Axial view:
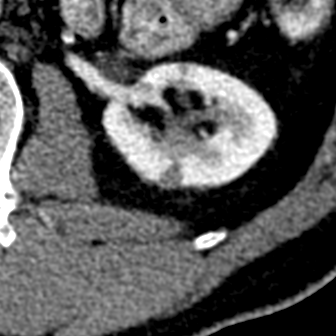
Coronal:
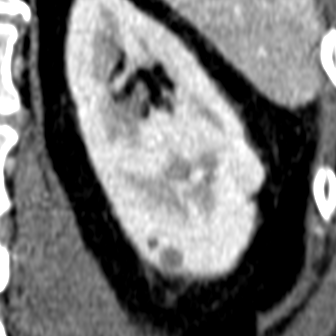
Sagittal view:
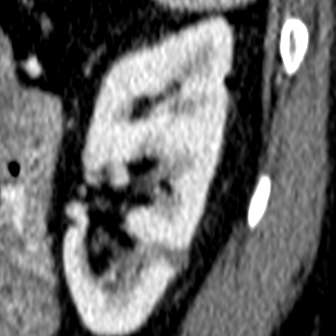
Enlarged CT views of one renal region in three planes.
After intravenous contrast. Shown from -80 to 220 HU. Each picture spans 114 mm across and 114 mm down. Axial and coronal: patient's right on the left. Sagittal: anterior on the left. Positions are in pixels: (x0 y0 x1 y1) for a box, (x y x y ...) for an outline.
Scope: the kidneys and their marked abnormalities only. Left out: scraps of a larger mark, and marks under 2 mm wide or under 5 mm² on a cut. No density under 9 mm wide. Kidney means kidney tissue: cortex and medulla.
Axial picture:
Left kidney tissue: outline (170 62 181 64 179 69 184 73 188 71 186 64 196 64 205 68 221 70 225 75 230 75 241 80 245 86 249 86 255 90 259 96 266 101 275 117 277 134 273 138 270 148 266 152 266 156 263 157 256 166 245 171 241 177 231 180 229 184 223 186 181 186 183 174 179 168 180 165 178 162 169 166 159 179 148 179 144 177 140 171 134 170 130 166 130 161 126 159 123 154 114 147 114 143 108 139 103 123 103 116 105 114 106 106 114 99 122 102 129 102 124 105 131 106 135 116 138 117 141 122 147 124 151 130 159 133 167 133 176 139 187 139 193 135 210 133 214 129 214 118 208 114 208 110 203 101 199 99 193 91 179 90 177 88 163 88 159 92 154 92 142 86 143 78 146 77 153 68 157 68), at the level of its lower pole.
The left kidney has a focal lesion of 10 by 7 mm, posteromedial part, at (155 160 185 188). Left renal focal lesion, at (177 62 190 75); smaller than 5 mm in this plane.
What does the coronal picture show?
Left kidney tissue: outline (76 0 130 0 140 10 149 13 154 20 159 21 169 29 188 48 240 119 244 133 259 155 260 162 264 168 264 180 256 198 258 211 256 231 238 263 225 275 218 277 186 277 181 275 178 269 183 262 183 255 180 251 172 248 162 254 161 261 164 266 160 269 153 266 135 248 134 244 124 232 123 226 116 217 89 161 86 146 78 126 75 102 69 90 67 76 68 31 70 15).
Focal lesion of the left kidney, at (146 236 159 248); under 5 mm on this cut. 8 by 8 mm focal lesion of the left kidney, lower pole, at (158 245 186 272).
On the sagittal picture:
Left kidney tissue: outline (211 17 224 19 231 27 233 31 233 59 230 73 226 79 228 103 222 150 218 155 213 178 209 182 206 192 204 213 200 217 195 235 191 239 188 249 177 248 171 250 166 247 163 250 164 258 170 267 176 269 176 273 171 279 166 289 166 293 160 298 159 302 139 329 126 335 96 335 90 332 83 318 80 316 75 298 71 293 68 284 68 277 62 259 64 238 71 228 76 225 84 225 86 228 84 236 88 251 88 261 91 270 103 285 116 285 134 274 135 265 138 262 138 258 131 253 133 249 133 237 126 230 126 217 135 207 147 205 155 194 168 186 168 177 166 173 160 169 158 160 155 157 142 158 137 162 109 162 97 172 88 172 86 170 85 151 91 119 95 115 97 93 110 67 120 57 137 48 149 47 160 39 167 38 198 21).
10 by 8 mm focal lesion of the left kidney, posterior lower pole, at (160 245 189 274).
The focal lesion at (155 160 185 188) (axial), (158 245 186 272) (coronal) and (160 245 189 274) (sagittal) is one and the same: left kidney, posteromedial lower pole, 9 mm wide, 8 mm deep and 8 mm tall on these cuts.